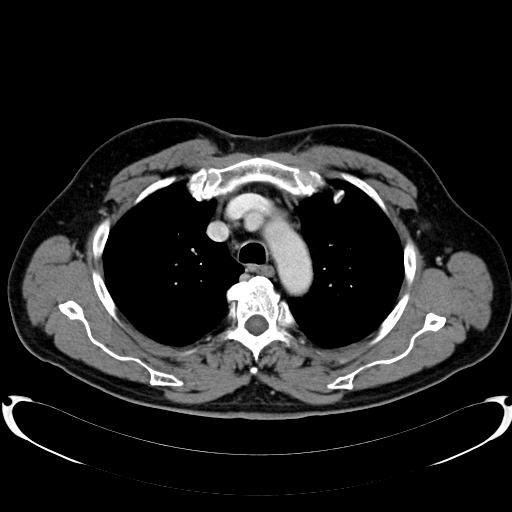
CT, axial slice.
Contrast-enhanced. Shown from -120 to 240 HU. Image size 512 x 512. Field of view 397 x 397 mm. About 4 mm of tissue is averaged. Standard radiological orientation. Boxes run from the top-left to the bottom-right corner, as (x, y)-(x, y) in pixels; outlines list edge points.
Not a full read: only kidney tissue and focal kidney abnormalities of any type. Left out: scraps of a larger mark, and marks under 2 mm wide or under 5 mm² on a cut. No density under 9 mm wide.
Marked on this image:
The slice lies above the level of the kidneys, by roughly 22 cm; no kidney tissue is cut.